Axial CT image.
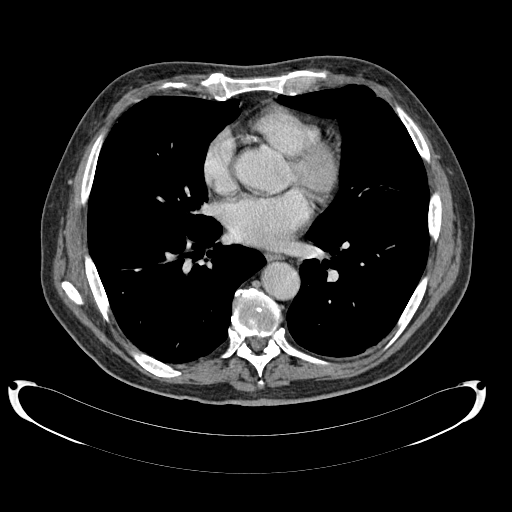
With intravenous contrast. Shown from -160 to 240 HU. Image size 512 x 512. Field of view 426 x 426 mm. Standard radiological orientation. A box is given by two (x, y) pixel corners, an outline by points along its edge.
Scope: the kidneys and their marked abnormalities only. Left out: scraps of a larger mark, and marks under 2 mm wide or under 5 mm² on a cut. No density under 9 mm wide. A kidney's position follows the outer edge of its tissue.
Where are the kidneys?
This slice is roughly 10 cm above the level of the kidneys and shows no kidney.
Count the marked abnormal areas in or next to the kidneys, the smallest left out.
None.